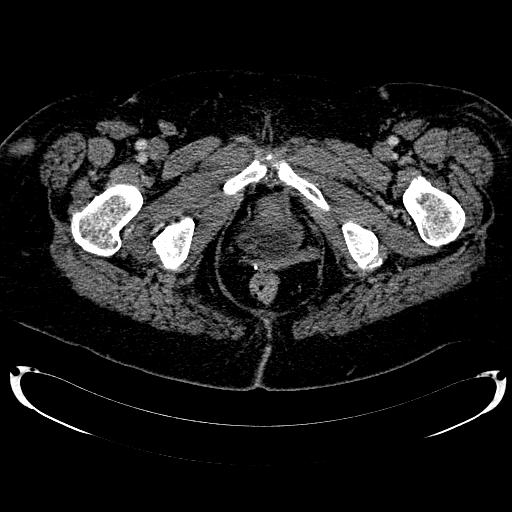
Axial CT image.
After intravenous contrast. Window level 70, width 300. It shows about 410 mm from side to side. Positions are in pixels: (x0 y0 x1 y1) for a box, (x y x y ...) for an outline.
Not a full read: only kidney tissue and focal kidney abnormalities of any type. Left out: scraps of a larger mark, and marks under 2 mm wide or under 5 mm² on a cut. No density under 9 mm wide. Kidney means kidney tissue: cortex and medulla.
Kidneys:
No kidney is on this slice, which lies about 19 cm below the level of the kidney.